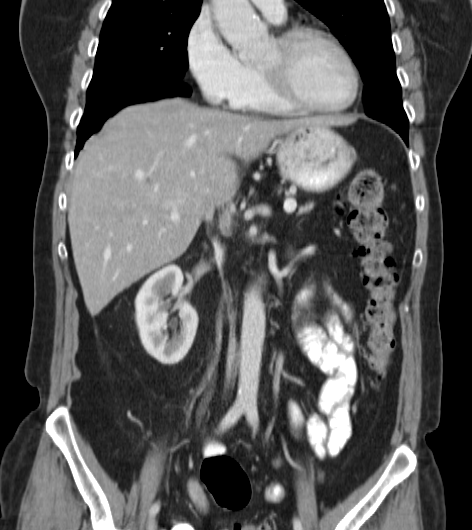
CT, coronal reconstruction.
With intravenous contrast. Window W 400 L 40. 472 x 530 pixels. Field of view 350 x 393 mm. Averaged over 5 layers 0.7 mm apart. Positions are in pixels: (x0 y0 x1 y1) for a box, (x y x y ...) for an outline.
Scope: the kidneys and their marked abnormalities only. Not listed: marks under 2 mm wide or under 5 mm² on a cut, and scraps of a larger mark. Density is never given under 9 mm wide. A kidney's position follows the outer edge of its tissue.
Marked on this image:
Right kidney tissue: outline (168 265 175 265 181 271 183 275 181 294 183 298 195 309 198 320 198 327 194 335 190 349 181 361 174 366 166 366 162 364 154 358 144 347 138 329 135 302 137 299 136 296 149 278 156 271). No left kidney on this image.
No focal abnormality is recorded in the right kidney on this cut.